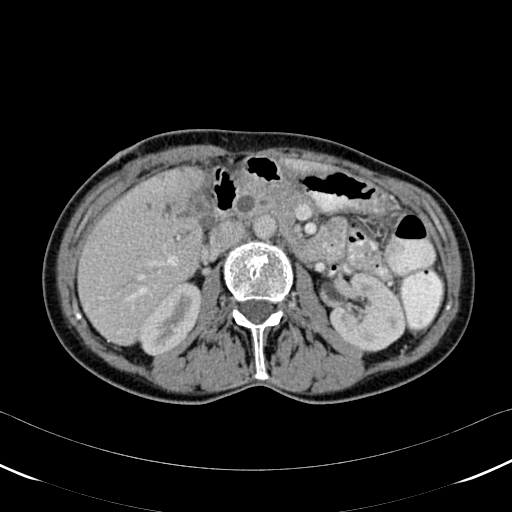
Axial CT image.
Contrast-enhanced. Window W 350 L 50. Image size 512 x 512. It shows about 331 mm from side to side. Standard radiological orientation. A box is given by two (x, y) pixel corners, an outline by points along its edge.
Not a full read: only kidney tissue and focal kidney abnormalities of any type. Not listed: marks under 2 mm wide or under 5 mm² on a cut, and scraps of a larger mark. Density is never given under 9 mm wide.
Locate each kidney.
The right renal parenchyma is at (137, 281)-(203, 356), at the level of its upper third. The left renal parenchyma is at (329, 272)-(406, 353), cut through its middle third.
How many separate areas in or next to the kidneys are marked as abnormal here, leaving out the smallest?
None.
No focal abnormality is marked in either kidney on this image.